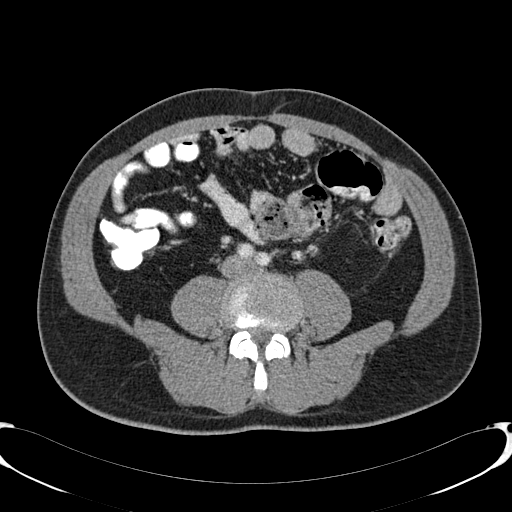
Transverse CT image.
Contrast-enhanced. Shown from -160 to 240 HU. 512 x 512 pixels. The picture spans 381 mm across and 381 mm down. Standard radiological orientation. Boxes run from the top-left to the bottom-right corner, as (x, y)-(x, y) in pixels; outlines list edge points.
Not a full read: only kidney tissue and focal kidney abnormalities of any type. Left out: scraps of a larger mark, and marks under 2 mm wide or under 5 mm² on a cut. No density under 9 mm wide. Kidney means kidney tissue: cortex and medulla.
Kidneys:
No kidney is on this slice, which lies roughly 3 cm below the level of the kidneys.